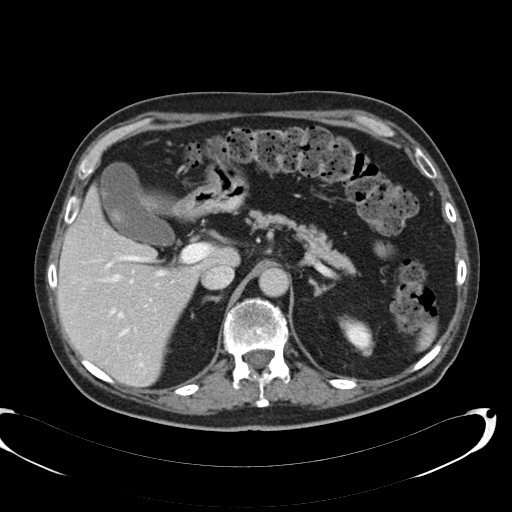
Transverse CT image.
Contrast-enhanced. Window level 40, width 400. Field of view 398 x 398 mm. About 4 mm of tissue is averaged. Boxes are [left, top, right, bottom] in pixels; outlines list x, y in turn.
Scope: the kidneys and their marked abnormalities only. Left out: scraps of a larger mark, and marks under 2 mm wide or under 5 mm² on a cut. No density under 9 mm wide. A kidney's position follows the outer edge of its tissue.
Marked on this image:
No right kidney on this image. Left kidney tissue: [339, 316, 375, 357]; the slice crosses its upper pole.
No lesion is recorded in the left kidney on this cut.